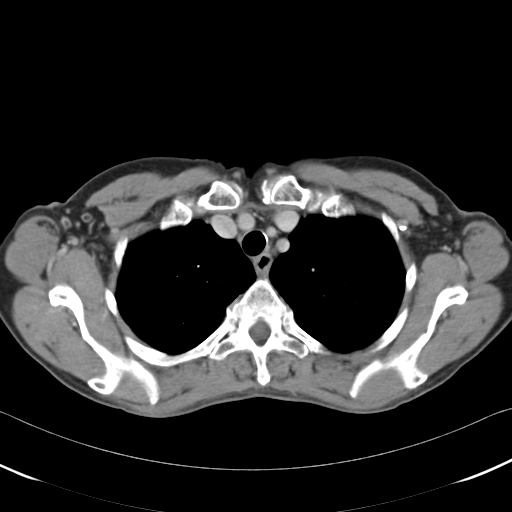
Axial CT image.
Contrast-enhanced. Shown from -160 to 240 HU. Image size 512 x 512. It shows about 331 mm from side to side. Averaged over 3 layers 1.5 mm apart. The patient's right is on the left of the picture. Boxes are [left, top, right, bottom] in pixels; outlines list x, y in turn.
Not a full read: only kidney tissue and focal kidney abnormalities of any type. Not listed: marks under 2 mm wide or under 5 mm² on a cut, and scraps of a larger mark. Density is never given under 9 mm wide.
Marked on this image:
The slice lies above the level of the kidneys, by about 21 cm; no kidney tissue is cut.